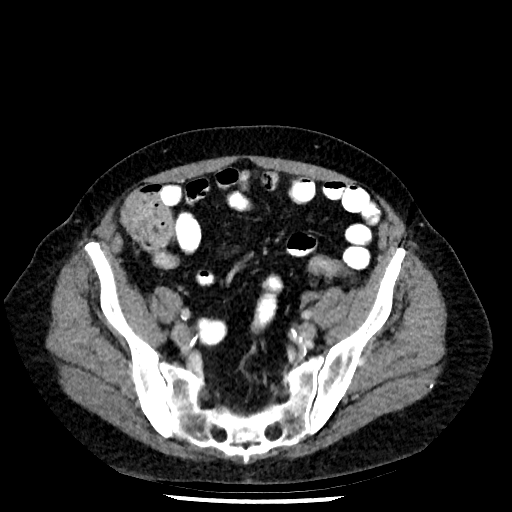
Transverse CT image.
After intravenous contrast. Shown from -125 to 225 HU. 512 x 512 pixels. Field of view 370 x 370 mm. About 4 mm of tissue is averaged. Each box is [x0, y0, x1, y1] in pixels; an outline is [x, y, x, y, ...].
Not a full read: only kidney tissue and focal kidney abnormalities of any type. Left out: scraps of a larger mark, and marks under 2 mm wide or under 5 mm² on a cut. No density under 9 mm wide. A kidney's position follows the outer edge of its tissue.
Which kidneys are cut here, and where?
The slice lies below the level of the kidneys, by about 7 cm; no kidney tissue is cut.
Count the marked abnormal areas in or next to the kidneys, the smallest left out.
None.